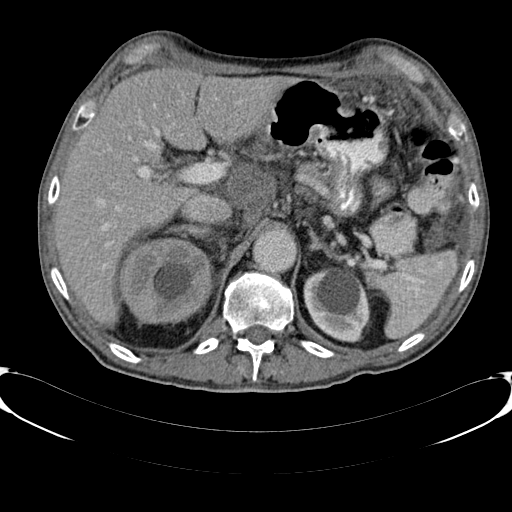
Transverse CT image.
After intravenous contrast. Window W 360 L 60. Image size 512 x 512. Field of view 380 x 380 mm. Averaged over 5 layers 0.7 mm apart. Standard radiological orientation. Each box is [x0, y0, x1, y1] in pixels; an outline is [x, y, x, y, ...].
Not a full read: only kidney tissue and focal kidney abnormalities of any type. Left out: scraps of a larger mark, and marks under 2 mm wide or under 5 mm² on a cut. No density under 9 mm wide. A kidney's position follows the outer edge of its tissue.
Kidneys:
Right kidney [117, 238, 213, 325]. Left kidney tissue: outline [327, 268, 330, 269, 321, 279, 317, 287, 317, 294, 321, 302, 321, 305, 330, 313, 340, 316, 345, 316, 352, 312, 357, 307, 361, 299, 361, 284, 367, 294, 369, 319, 363, 330, 361, 337, 358, 340, 343, 341, 334, 338, 323, 332, 312, 321, 309, 316, 304, 300, 305, 285, 313, 274, 321, 269], at the level of its upper third.
The left kidney has a focal lesion of 37 mm, anterior part, outline [332, 268, 343, 268, 351, 271, 358, 280, 362, 290, 361, 300, 357, 308, 346, 316, 339, 316, 329, 313, 321, 306, 321, 303, 317, 295, 317, 286, 321, 278, 328, 270]; average density 5 HU, close to water in density.
No focal lesion is recorded in the right kidney on this cut.